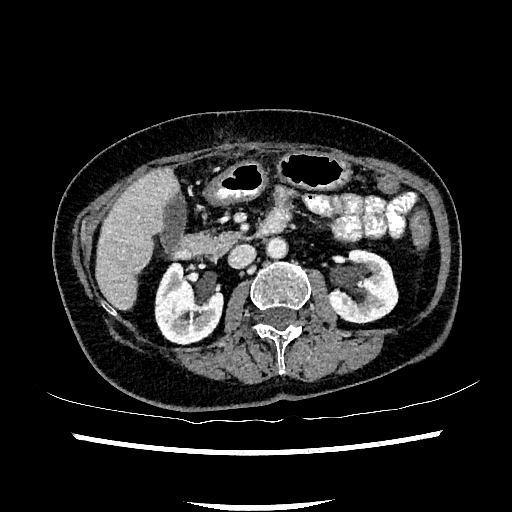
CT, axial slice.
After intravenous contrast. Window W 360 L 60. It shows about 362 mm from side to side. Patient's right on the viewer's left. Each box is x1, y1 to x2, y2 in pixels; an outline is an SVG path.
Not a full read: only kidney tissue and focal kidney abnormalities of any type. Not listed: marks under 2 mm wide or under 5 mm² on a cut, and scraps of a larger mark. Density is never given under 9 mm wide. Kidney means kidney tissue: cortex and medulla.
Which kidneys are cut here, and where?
The right renal parenchyma is at x1=153 y1=261 x2=226 y2=346, at the level of its middle third. The left renal parenchyma is at x1=328 y1=248 x2=400 y2=325; the slice crosses its middle third.
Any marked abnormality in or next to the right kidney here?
No. The right kidney shows no marked abnormality here.
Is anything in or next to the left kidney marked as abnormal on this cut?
No. No abnormality is recorded in the left kidney on this cut.